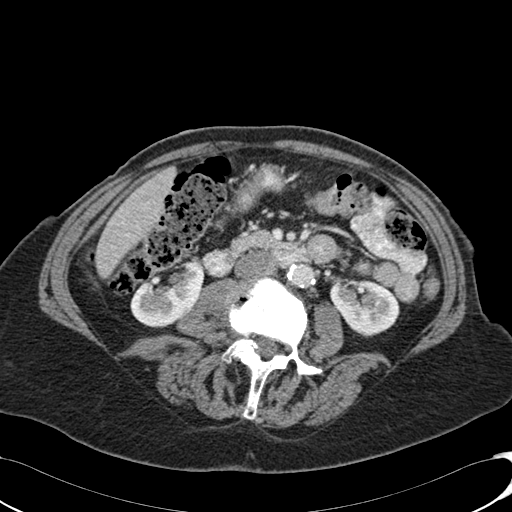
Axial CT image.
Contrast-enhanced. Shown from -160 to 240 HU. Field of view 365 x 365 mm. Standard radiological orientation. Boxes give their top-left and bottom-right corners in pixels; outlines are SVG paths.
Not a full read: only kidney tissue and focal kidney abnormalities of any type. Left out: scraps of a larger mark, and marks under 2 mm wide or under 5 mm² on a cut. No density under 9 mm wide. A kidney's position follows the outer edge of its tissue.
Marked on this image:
The right renal parenchyma is at x1=129 y1=260 x2=205 y2=329. Left kidney tissue: x1=328 y1=280 x2=400 y2=337, cut through its lower pole.
No focal abnormality is marked in either kidney on this image.